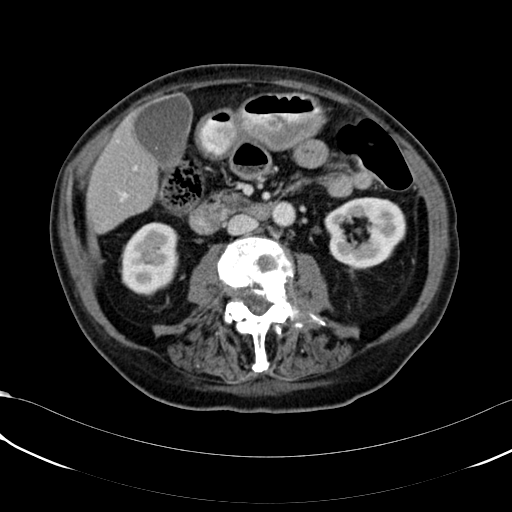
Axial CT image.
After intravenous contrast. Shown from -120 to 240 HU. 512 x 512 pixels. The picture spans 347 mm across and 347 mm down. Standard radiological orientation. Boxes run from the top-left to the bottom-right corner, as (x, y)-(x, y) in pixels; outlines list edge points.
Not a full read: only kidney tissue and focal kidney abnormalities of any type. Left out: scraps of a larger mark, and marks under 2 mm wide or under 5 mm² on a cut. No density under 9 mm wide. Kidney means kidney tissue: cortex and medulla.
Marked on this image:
The right renal parenchyma is at (120, 221)-(179, 297); the slice crosses its lower pole. Left kidney (323, 196)-(408, 271).
No focal abnormality is marked in either kidney on this image.